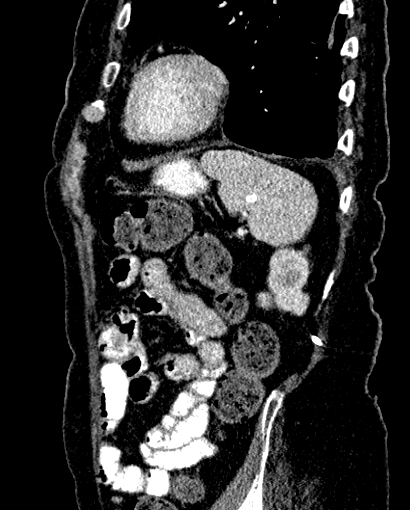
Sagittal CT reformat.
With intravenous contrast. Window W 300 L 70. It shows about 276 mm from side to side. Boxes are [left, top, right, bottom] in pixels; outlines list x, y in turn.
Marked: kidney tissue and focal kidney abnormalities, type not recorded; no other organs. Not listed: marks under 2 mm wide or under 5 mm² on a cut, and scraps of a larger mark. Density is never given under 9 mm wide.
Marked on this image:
Left kidney tissue: outline [282, 250, 299, 252, 309, 263, 309, 278, 304, 287, 304, 290, 307, 296, 307, 307, 305, 311, 301, 314, 292, 314, 280, 310, 275, 306, 272, 300, 270, 301, 269, 306, 263, 306, 260, 302, 261, 294, 267, 291, 269, 288, 270, 263, 272, 261, 272, 258].
No lesion is recorded in the left kidney on this cut.